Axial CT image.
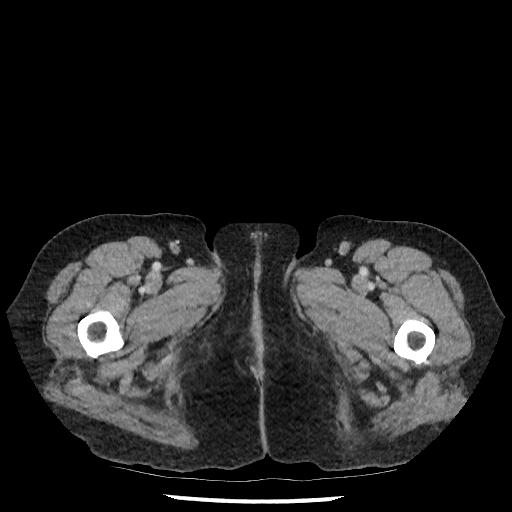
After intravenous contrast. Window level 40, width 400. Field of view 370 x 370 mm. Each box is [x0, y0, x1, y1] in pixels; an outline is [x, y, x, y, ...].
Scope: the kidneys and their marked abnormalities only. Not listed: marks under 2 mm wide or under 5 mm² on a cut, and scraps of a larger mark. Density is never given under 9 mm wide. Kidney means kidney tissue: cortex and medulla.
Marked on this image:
This slice is about 21 cm below the level of the kidneys and shows no kidney.